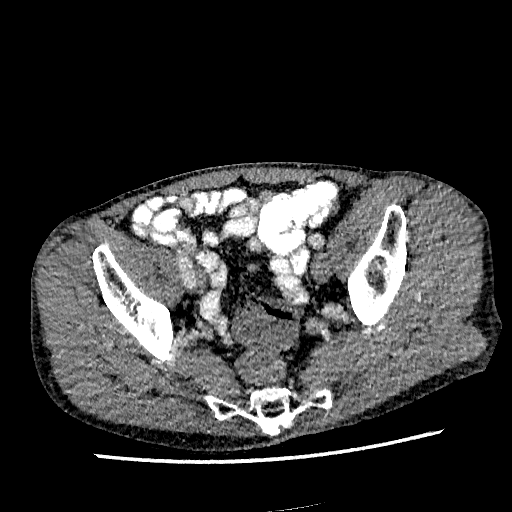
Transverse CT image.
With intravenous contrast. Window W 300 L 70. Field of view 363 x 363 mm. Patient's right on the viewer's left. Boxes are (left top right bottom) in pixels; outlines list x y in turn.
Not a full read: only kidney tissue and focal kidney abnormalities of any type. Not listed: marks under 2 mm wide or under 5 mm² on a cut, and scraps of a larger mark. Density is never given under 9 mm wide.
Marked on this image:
The slice lies below the level of the kidneys, by roughly 10 cm; no kidney tissue is cut.